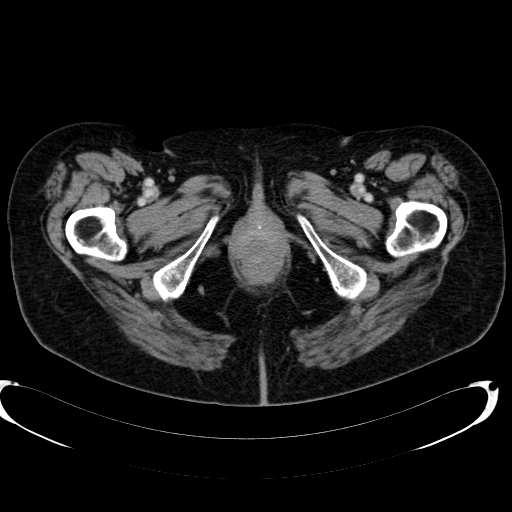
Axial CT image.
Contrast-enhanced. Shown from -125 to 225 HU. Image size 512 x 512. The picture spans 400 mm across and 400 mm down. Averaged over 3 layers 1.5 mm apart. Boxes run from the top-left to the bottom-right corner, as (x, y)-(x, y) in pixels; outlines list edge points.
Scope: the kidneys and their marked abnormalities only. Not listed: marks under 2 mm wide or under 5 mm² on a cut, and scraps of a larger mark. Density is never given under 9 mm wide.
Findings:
The slice lies below the level of the kidneys, by roughly 19 cm; no kidney tissue is cut.